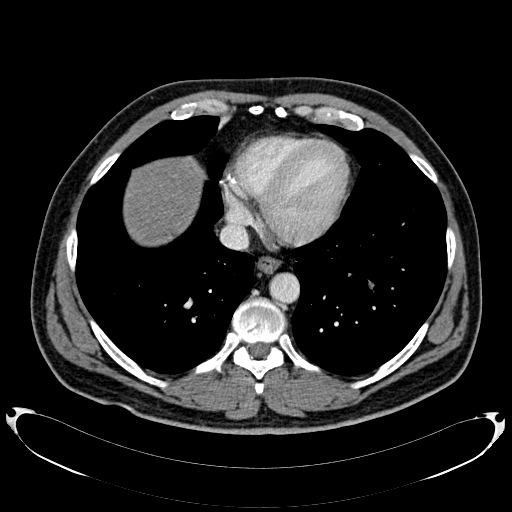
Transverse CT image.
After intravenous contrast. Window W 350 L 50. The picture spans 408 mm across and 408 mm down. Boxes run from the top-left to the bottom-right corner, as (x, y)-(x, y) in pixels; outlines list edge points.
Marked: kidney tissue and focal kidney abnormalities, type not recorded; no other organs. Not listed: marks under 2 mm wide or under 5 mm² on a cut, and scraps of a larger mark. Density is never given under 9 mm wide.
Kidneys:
The slice lies above the level of the kidneys, by about 11 cm; no kidney tissue is cut.